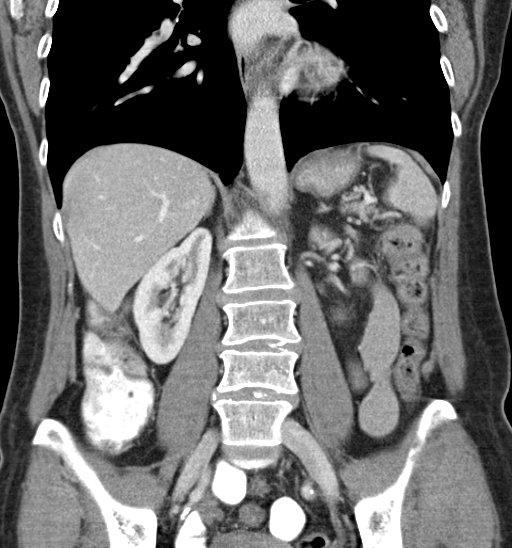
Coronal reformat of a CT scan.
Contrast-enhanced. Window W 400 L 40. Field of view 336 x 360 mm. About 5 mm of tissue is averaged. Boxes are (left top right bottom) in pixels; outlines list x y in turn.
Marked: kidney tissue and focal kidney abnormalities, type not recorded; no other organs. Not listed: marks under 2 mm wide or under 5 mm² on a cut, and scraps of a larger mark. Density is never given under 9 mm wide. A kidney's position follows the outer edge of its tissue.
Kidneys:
Right kidney tissue: (131 225 214 366). Left kidney (310 232 336 247).
No focal abnormality is marked in either kidney on this image.